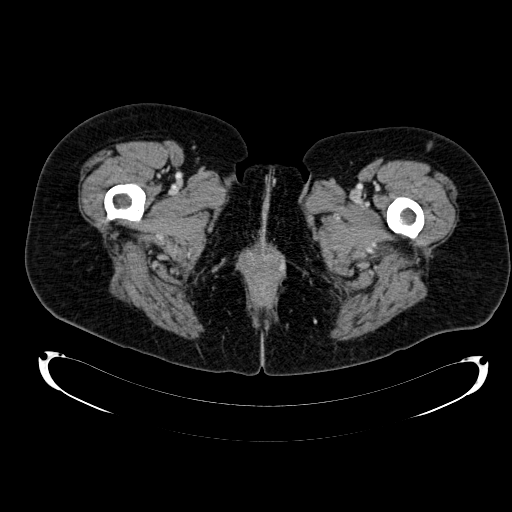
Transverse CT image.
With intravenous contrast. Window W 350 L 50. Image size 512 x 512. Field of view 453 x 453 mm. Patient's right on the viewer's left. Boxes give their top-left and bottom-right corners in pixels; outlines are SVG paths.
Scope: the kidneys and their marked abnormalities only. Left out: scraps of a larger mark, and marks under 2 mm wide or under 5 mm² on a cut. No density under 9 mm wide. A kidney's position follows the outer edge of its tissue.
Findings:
This slice is roughly 23 cm below the level of the kidneys and shows no kidney.